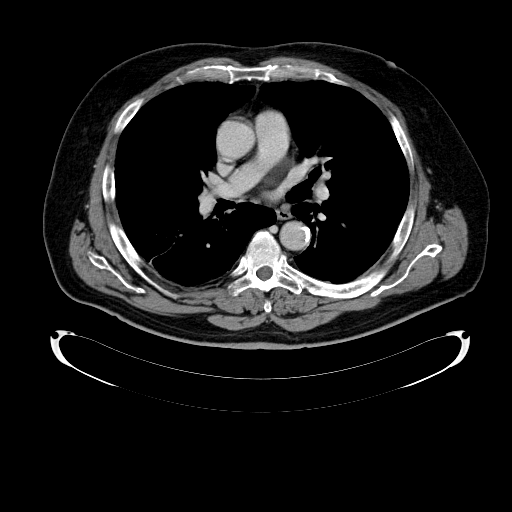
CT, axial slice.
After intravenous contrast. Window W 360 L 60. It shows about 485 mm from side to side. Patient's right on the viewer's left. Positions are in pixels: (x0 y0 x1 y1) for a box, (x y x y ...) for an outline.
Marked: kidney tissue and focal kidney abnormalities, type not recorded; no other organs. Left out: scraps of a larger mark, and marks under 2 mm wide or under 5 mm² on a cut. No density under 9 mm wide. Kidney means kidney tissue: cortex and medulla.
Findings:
The slice lies above the level of the kidneys, by roughly 14 cm; no kidney tissue is cut.